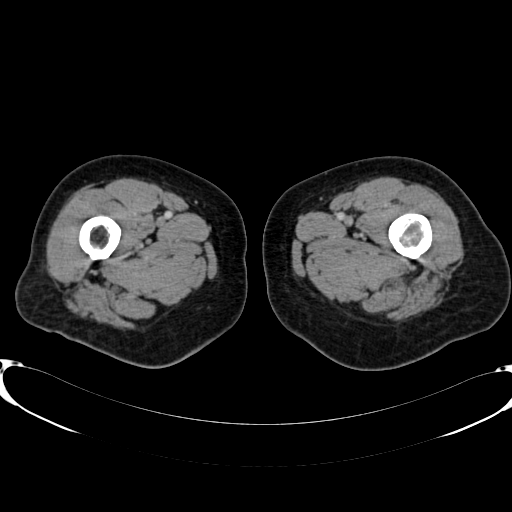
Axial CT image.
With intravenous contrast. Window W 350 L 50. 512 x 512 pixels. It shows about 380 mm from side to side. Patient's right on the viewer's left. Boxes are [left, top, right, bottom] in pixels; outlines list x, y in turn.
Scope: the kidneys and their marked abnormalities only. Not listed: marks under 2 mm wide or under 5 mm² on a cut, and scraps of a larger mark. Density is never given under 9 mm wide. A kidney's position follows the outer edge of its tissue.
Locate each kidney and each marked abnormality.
No kidney is on this slice, which lies about 26 cm below the level of the kidneys.